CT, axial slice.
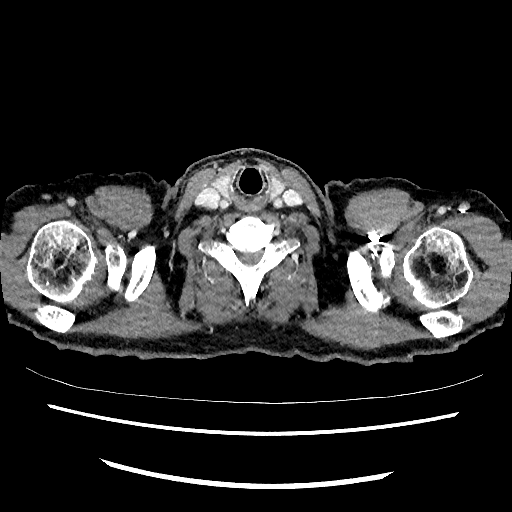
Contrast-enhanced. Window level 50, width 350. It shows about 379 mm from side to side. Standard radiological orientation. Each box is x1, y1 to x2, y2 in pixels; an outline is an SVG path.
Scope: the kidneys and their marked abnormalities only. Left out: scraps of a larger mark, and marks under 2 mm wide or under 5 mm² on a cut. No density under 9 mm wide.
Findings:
No kidney is on this slice, which lies roughly 31 cm above the level of the kidneys.